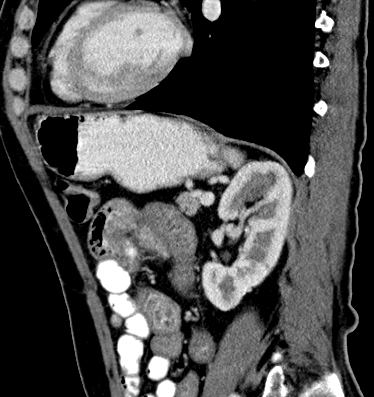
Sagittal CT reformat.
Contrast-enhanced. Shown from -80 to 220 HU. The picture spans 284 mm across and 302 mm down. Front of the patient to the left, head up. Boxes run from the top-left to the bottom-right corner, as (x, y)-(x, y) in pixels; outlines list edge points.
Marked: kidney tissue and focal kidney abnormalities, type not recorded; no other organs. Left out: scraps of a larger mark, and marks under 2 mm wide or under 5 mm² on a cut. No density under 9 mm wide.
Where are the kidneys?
Left kidney tissue: outline (263, 159) (278, 162) (284, 166) (289, 175) (292, 185) (291, 210) (286, 229) (284, 245) (276, 264) (268, 275) (256, 287) (247, 292) (236, 306) (228, 311) (221, 311) (216, 308) (206, 296) (202, 284) (203, 269) (206, 263) (211, 260) (217, 260) (224, 266) (228, 267) (231, 266) (235, 262) (239, 256) (240, 248) (247, 237) (248, 222) (253, 214) (246, 213) (236, 219) (221, 219) (218, 214) (220, 200) (227, 187) (241, 168) (251, 161) (258, 161).
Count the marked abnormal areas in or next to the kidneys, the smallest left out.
One.
- The left kidney has a lesion of 16 x 12 mm, lower pole, at (218, 275)-(236, 298); mean about 50 HU, darker than the nearby kidney tissue (about 155 HU).